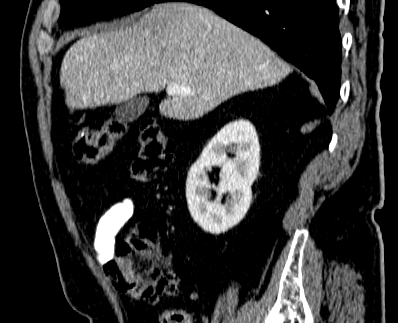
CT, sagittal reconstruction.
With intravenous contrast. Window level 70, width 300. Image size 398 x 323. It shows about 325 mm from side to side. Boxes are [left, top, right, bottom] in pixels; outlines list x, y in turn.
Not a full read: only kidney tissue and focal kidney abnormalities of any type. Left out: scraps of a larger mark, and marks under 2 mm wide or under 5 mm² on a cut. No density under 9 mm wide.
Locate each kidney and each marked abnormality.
Right kidney [185, 117, 262, 235].